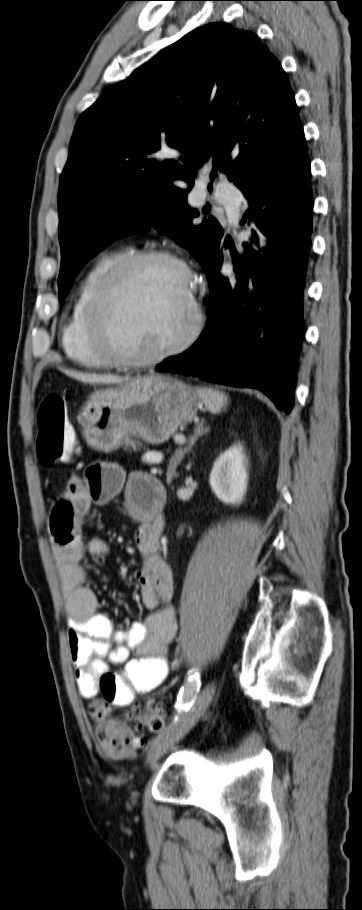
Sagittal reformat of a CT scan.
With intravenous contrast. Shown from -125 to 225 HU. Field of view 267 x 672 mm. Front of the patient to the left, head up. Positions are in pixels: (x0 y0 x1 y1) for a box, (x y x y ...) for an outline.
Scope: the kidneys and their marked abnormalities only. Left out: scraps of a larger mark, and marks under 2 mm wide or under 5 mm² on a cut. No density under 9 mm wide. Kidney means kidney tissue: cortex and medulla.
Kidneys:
Left kidney (208 441 250 508).
No focal abnormality is marked in the left kidney on this image.